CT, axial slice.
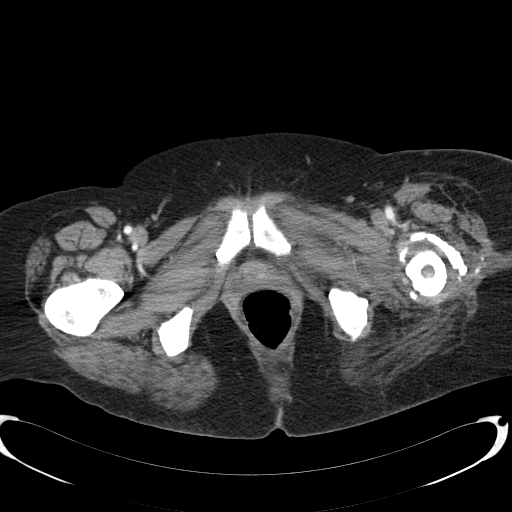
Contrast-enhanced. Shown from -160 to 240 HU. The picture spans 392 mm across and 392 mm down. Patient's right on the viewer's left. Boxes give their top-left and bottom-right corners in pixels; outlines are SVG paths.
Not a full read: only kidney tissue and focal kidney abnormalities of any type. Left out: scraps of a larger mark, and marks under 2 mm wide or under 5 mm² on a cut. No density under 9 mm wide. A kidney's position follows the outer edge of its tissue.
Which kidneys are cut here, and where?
No kidney is on this slice, which lies roughly 23 cm below the level of the kidneys.
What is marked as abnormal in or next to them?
None.